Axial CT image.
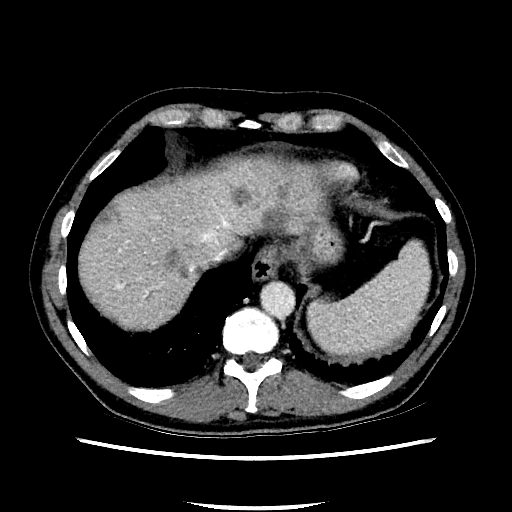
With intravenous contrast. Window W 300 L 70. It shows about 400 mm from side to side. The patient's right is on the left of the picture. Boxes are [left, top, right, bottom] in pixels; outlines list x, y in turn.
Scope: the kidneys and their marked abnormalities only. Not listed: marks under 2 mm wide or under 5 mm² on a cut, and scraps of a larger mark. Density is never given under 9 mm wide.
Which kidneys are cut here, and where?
This slice is roughly 5 cm above the level of the kidneys and shows no kidney.
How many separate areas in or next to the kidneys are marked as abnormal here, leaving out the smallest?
None.